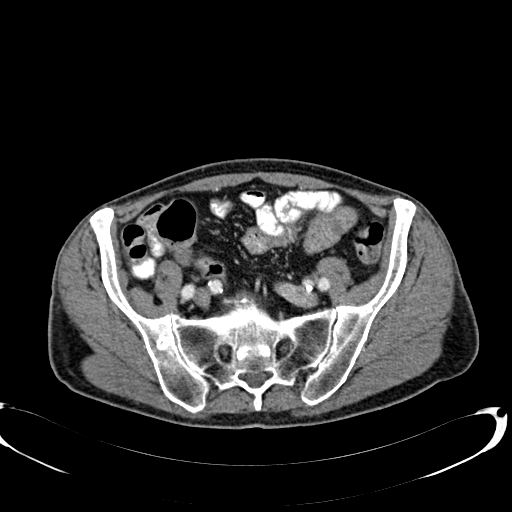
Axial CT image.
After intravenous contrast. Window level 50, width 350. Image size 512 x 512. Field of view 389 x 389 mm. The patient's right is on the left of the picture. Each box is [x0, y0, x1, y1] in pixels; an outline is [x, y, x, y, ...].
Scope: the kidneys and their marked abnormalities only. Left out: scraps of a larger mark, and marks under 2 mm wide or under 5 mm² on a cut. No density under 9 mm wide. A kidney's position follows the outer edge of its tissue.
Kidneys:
The slice lies below the level of the kidney, by roughly 9 cm; no kidney tissue is cut.